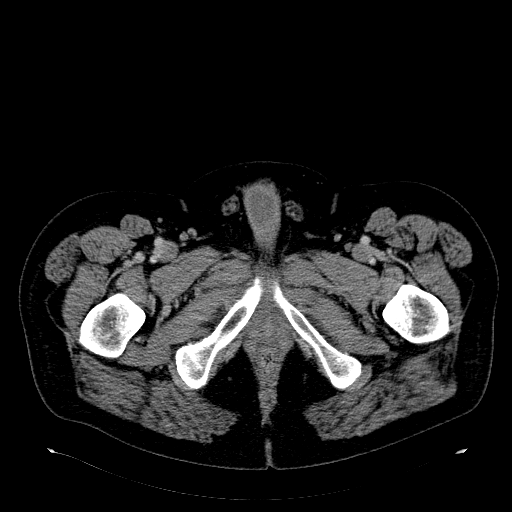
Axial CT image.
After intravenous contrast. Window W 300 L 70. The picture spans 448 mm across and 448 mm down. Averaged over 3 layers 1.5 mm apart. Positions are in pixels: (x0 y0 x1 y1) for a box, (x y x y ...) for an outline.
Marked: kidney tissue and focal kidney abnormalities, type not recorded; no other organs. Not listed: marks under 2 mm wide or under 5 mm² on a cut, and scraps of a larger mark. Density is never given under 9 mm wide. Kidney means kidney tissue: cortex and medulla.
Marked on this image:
The slice lies below the level of the kidneys, by roughly 27 cm; no kidney tissue is cut.